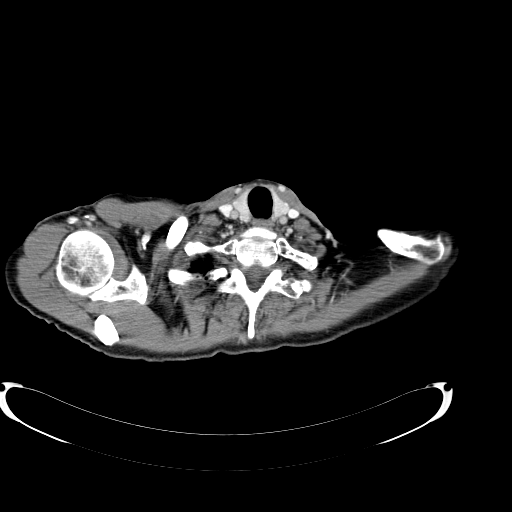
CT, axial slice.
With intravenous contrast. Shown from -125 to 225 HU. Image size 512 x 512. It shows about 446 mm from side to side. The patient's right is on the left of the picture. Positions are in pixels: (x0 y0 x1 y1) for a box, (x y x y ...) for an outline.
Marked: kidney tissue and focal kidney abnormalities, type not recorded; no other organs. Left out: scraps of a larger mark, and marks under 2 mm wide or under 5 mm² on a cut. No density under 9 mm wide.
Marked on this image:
The slice lies above the level of the kidneys, by roughly 29 cm; no kidney tissue is cut.